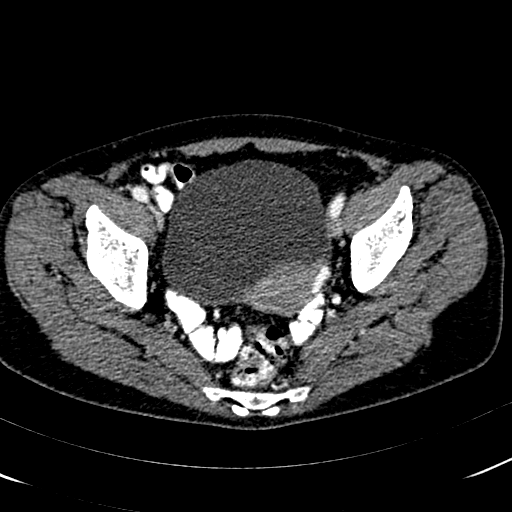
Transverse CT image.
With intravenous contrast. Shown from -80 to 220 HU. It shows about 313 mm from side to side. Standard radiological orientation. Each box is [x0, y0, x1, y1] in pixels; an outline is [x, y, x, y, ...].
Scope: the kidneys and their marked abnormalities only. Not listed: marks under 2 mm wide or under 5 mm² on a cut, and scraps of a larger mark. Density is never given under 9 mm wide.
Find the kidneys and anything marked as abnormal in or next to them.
The slice lies below the level of the kidneys, by about 14 cm; no kidney tissue is cut.